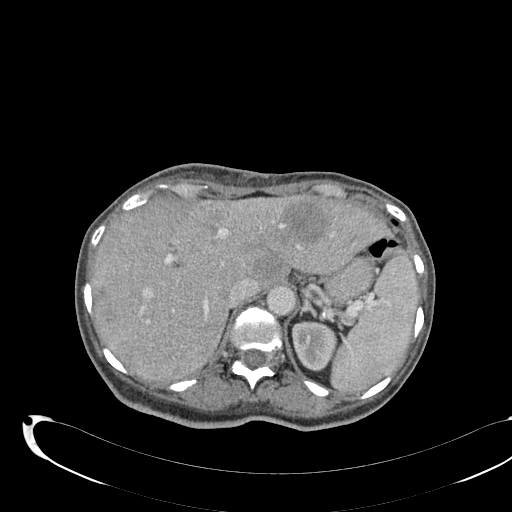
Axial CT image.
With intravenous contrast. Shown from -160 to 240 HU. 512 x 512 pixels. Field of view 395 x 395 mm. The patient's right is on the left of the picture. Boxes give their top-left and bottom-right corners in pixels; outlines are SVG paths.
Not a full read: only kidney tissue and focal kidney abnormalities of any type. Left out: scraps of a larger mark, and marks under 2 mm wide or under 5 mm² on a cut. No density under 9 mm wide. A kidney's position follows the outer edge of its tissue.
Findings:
The right kidney is not seen on this cut. The left renal parenchyma is at x1=290 y1=321 x2=337 y2=371, at the level of its upper pole.
No abnormality is recorded in the left kidney on this cut.